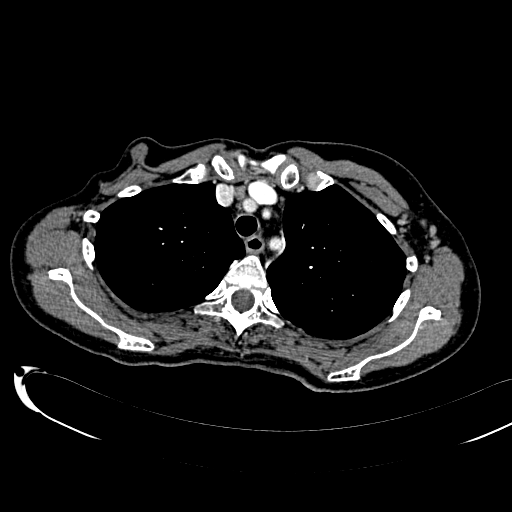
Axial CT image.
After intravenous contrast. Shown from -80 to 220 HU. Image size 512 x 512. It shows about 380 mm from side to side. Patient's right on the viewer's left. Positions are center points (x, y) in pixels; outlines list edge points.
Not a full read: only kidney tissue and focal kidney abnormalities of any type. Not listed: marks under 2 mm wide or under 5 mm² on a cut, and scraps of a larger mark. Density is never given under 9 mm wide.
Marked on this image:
No kidney is on this slice, which lies roughly 19 cm above the level of the kidneys.